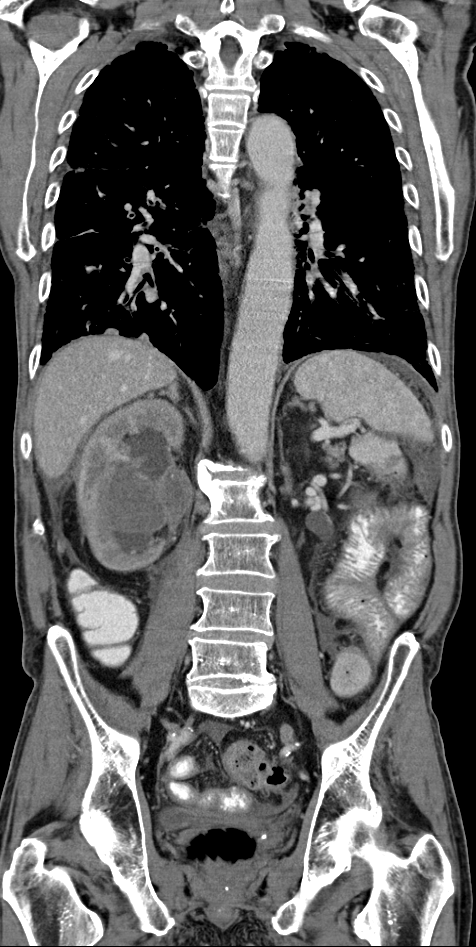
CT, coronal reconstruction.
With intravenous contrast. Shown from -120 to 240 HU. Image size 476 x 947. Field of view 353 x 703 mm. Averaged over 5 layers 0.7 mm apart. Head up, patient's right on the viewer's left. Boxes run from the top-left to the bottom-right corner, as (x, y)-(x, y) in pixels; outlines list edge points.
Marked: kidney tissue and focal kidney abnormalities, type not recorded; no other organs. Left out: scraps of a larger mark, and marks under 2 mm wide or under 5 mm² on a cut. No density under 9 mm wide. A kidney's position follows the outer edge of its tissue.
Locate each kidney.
Right kidney tissue: outline (147, 398) (154, 398) (166, 402) (174, 409) (181, 418) (186, 433) (185, 438) (181, 442) (181, 446) (178, 448) (172, 448) (168, 446) (163, 438) (163, 435) (158, 431) (144, 429) (139, 432) (128, 433) (123, 438) (121, 449) (125, 454) (132, 457) (133, 463) (112, 464) (101, 473) (93, 475) (88, 478) (84, 490) (84, 494) (95, 502) (96, 509) (103, 521) (101, 523) (103, 526) (109, 526) (112, 528) (118, 528) (122, 530) (138, 532) (121, 533) (116, 534) (114, 536) (114, 539) (120, 545) (121, 549) (125, 553) (139, 553) (150, 540) (156, 538) (161, 538) (164, 540) (163, 552) (151, 566) (142, 569) (134, 569) (128, 572) (121, 572) (108, 569) (98, 560) (94, 554) (89, 539) (84, 531) (81, 510) (77, 500) (77, 491) (74, 474) (77, 459) (83, 447) (84, 441) (96, 428) (106, 418) (114, 413) (130, 404). On the left, this cut meets only the lesion; it joins the kidney tissue on other slices.
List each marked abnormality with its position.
83 x 50 mm lesion of the right kidney, medial part, outline (114, 463) (140, 464) (149, 476) (154, 477) (156, 479) (158, 479) (160, 477) (159, 475) (168, 467) (176, 466) (184, 469) (194, 487) (195, 494) (184, 504) (188, 512) (182, 520) (182, 522) (168, 523) (155, 529) (146, 531) (120, 530) (117, 528) (102, 526) (102, 520) (96, 511) (94, 503) (95, 503) (87, 498) (83, 493) (87, 478) (101, 472); about 35 HU inside, hypodense to the adjacent parenchyma (65 HU).
The left kidney has a lesion of 24 x 17 mm, at (305, 509)-(334, 542); attenuation near 10 HU, near water density.